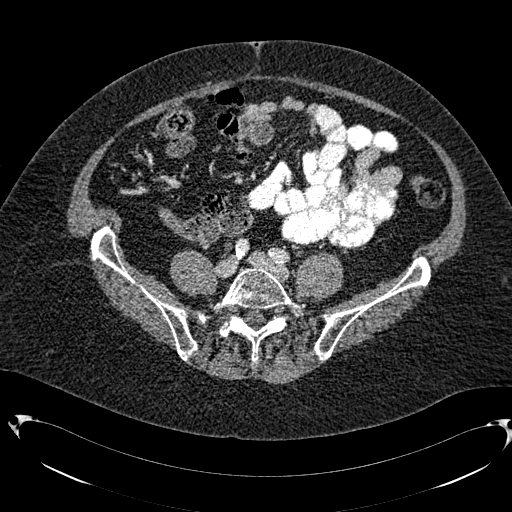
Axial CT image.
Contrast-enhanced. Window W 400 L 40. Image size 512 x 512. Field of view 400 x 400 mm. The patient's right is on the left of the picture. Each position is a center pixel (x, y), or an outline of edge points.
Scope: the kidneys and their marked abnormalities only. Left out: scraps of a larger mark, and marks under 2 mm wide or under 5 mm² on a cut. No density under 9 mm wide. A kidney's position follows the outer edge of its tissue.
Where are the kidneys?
This slice is about 3 cm below the level of the kidneys and shows no kidney.
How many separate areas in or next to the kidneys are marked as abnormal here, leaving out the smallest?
None.